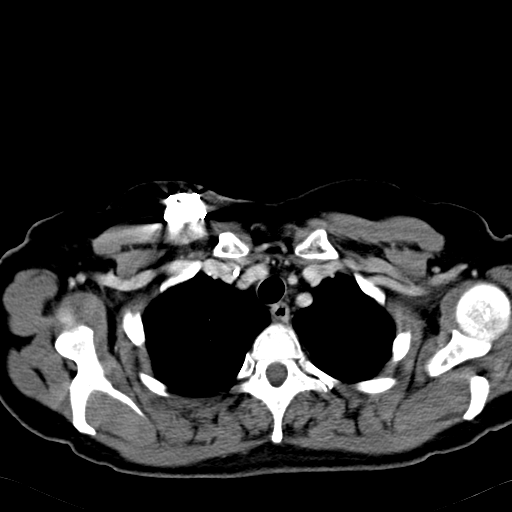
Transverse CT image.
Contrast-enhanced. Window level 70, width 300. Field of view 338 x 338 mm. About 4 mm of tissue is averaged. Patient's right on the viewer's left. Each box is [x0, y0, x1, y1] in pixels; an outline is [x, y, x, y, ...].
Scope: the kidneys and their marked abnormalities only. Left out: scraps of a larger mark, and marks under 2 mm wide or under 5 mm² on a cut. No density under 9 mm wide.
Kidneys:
This slice is roughly 20 cm above the level of the kidneys and shows no kidney.